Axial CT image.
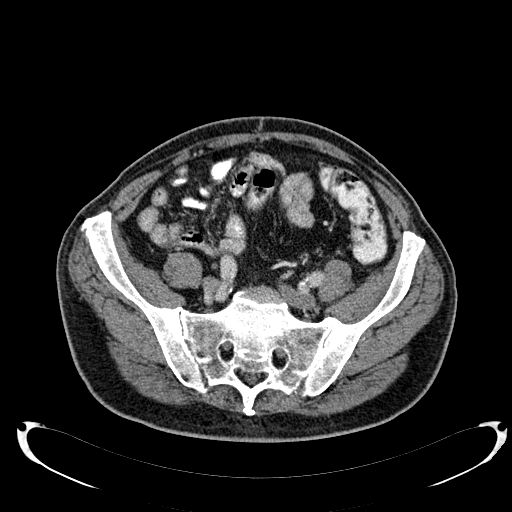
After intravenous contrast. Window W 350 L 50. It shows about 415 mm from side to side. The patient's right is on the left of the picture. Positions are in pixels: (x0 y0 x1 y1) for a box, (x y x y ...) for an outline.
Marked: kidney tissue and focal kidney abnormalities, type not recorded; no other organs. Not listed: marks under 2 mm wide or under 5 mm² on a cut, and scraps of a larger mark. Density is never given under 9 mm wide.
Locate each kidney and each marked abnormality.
No kidney is on this slice, which lies roughly 7 cm below the level of the kidneys.